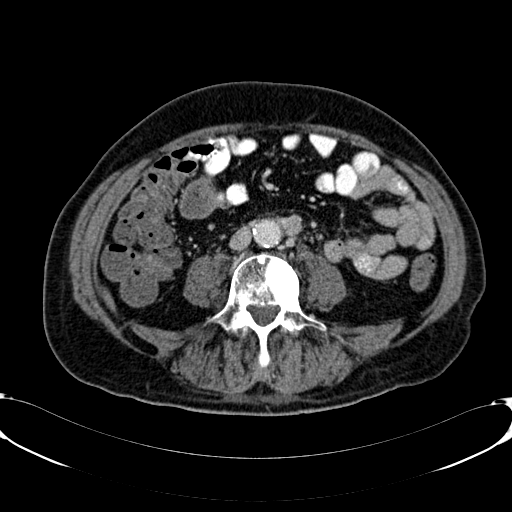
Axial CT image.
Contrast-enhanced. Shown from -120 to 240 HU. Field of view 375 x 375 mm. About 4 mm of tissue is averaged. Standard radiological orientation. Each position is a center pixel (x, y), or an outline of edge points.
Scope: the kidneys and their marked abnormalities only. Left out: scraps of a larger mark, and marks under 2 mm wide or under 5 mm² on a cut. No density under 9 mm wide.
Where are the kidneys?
This slice is less than 3 cm below the level of the kidneys and shows no kidney.
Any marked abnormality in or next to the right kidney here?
No.
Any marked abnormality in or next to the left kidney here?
No.